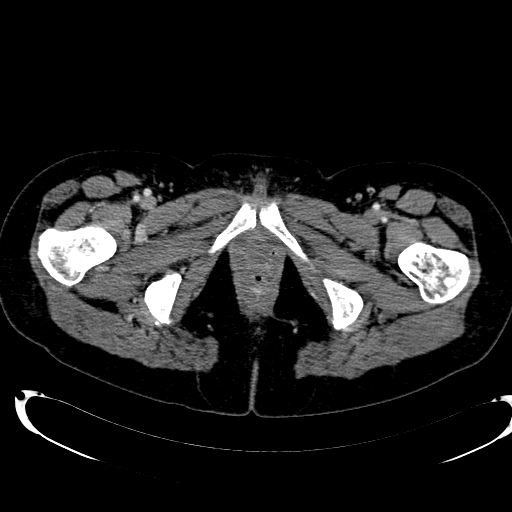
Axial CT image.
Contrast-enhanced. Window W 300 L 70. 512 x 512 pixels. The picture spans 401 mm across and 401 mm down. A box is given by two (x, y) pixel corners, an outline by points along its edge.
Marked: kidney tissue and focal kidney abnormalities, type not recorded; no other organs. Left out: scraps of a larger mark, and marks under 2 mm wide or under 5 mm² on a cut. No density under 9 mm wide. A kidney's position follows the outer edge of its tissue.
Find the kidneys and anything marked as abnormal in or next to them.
No kidney is on this slice, which lies about 18 cm below the level of the kidneys.